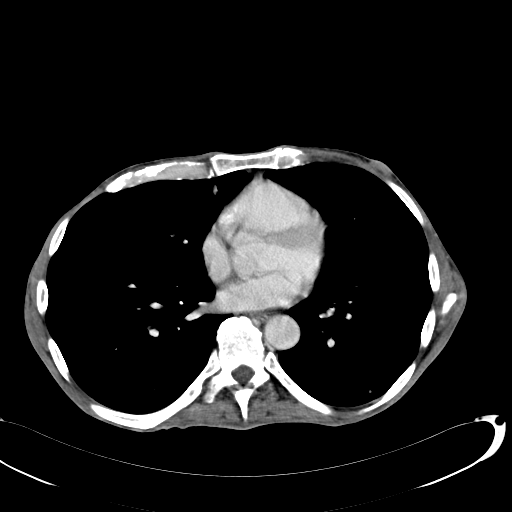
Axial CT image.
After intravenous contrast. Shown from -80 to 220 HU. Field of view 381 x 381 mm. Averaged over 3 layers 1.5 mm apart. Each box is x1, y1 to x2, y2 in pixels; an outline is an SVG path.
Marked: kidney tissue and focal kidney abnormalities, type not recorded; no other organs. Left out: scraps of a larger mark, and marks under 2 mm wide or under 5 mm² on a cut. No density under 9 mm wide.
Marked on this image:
The slice lies above the level of the kidney, by roughly 15 cm; no kidney tissue is cut.